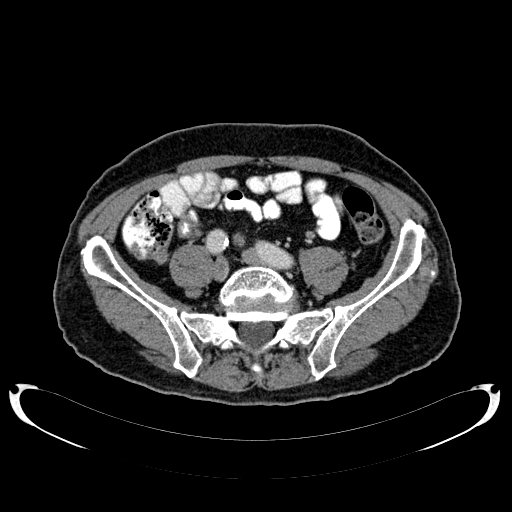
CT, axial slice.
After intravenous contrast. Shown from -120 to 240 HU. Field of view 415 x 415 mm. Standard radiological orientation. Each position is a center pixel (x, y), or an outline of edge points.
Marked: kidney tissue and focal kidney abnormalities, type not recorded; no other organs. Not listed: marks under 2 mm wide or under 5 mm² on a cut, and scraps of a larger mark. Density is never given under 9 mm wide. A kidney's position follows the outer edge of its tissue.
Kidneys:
The slice lies below the level of the kidneys, by about 7 cm; no kidney tissue is cut.